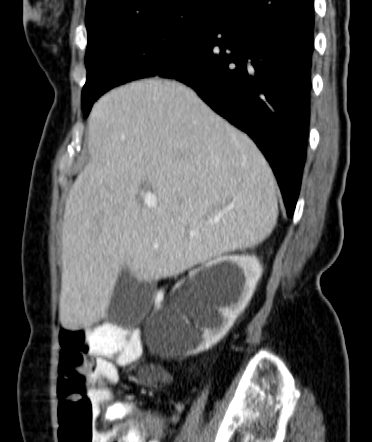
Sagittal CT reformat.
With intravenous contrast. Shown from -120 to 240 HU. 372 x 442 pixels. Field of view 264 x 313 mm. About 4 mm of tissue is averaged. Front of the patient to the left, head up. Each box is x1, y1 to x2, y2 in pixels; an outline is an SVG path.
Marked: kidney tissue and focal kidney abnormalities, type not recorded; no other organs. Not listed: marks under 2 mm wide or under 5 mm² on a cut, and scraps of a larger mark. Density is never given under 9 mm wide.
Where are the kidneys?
Right kidney tissue: x1=193 y1=252 x2=264 y2=355.
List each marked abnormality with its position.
No focal lesion is recorded in the right kidney on this cut.